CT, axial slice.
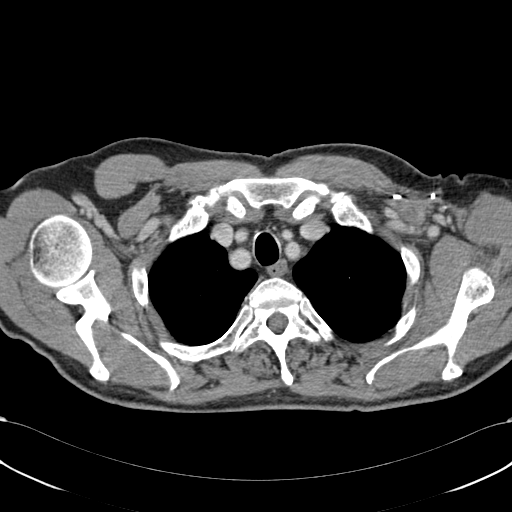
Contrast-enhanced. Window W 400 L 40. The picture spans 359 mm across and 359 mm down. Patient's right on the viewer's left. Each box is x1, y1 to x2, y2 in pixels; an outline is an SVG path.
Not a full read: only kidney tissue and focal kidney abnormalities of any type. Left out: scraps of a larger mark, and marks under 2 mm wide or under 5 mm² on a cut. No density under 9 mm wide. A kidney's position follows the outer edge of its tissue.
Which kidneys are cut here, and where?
The slice lies above the level of the kidneys, by roughly 25 cm; no kidney tissue is cut.
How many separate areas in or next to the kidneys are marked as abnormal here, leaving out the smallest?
None.